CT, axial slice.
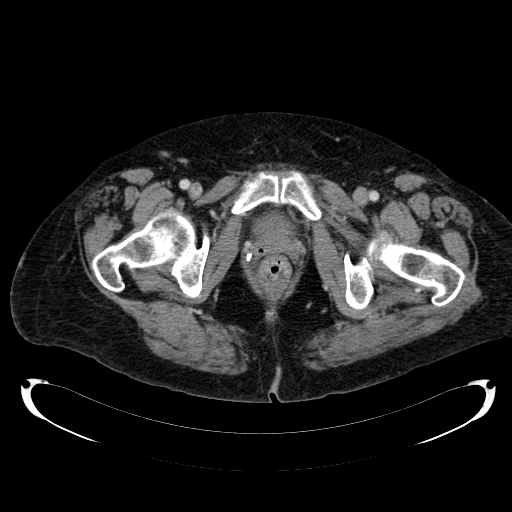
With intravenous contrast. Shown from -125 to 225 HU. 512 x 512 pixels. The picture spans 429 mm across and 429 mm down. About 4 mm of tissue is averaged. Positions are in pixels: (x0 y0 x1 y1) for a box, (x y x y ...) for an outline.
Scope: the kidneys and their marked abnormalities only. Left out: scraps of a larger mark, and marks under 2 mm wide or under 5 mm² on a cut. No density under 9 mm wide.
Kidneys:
No kidney is on this slice, which lies roughly 18 cm below the level of the kidney.